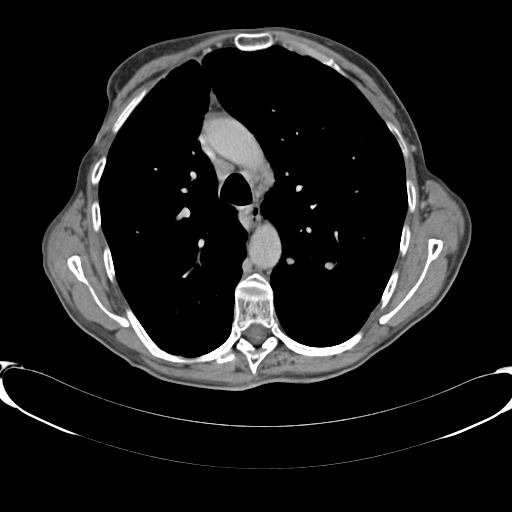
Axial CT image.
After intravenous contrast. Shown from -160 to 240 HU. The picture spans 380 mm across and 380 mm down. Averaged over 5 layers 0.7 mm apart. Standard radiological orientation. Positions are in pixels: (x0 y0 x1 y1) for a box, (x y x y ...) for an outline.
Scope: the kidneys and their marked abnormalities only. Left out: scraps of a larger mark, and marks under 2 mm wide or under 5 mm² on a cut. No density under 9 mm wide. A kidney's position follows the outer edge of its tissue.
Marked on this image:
The slice lies above the level of the kidneys, by roughly 14 cm; no kidney tissue is cut.